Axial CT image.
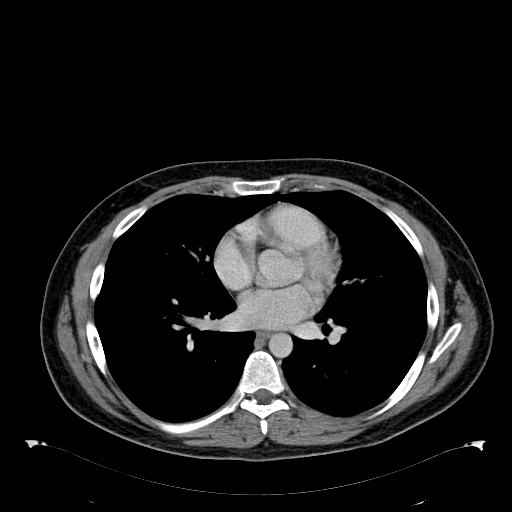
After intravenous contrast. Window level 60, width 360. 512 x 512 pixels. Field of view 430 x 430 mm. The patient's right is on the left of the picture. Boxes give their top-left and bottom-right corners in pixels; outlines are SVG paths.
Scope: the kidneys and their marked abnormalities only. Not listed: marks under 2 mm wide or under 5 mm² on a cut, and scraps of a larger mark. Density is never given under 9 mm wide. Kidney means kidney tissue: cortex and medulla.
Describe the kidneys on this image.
This slice is about 12 cm above the level of the kidneys and shows no kidney.